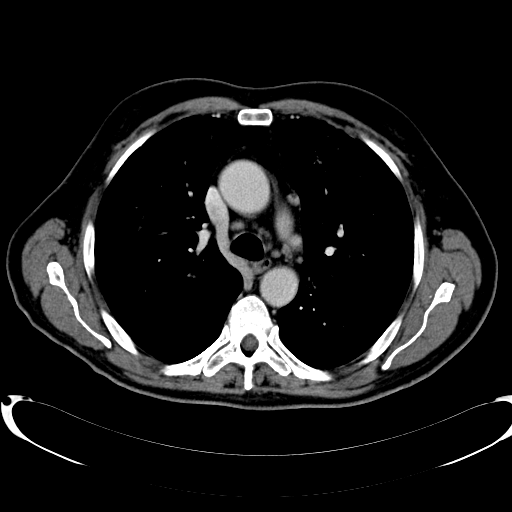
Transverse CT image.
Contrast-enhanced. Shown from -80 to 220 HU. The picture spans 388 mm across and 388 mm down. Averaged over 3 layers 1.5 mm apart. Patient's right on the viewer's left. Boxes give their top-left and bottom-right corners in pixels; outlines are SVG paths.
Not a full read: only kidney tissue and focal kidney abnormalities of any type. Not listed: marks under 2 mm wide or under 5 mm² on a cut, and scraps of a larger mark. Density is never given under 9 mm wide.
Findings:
This slice is roughly 20 cm above the level of the kidneys and shows no kidney.